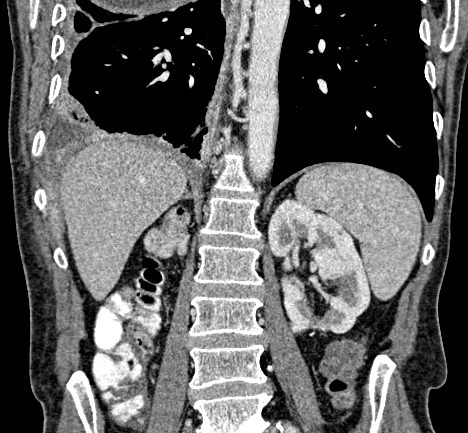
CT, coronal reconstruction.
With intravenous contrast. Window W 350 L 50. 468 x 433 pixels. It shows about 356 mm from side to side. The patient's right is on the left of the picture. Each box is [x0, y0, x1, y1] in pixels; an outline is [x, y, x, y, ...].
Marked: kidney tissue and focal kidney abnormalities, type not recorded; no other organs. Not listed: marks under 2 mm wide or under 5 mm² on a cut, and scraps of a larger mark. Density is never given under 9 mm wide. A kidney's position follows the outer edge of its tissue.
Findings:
There is no right kidney. The left renal parenchyma is at [266, 197, 372, 336].